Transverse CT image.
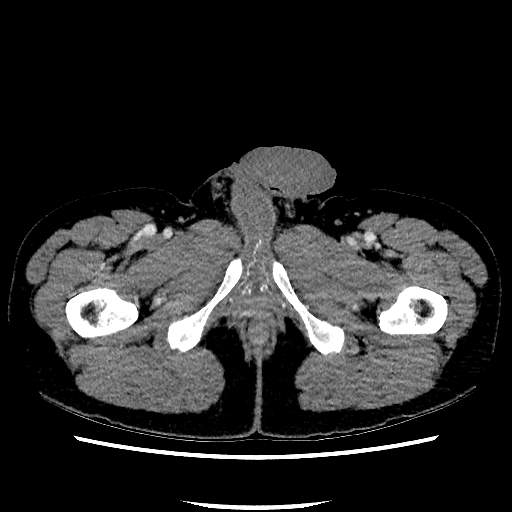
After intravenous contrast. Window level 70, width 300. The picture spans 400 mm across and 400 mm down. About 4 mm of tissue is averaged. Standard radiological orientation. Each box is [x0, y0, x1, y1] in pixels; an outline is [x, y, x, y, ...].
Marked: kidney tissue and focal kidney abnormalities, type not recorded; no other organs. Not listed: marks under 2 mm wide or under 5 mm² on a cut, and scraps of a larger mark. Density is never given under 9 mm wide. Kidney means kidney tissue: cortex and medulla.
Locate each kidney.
The slice lies below the level of the kidneys, by roughly 25 cm; no kidney tissue is cut.
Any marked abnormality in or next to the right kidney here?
No.
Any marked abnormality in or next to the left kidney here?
No.